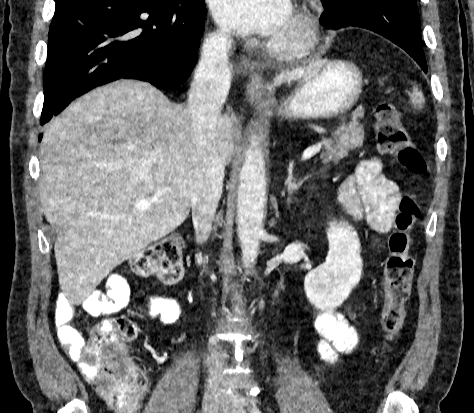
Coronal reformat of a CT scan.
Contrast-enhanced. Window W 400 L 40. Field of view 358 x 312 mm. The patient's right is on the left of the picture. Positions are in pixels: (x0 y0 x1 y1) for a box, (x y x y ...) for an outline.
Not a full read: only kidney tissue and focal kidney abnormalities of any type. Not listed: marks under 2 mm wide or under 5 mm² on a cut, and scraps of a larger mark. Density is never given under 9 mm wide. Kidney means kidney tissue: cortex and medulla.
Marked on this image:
The right kidney is not seen on this cut. The left renal parenchyma is at (302 219 364 312).
No focal abnormality is marked in the left kidney on this image.